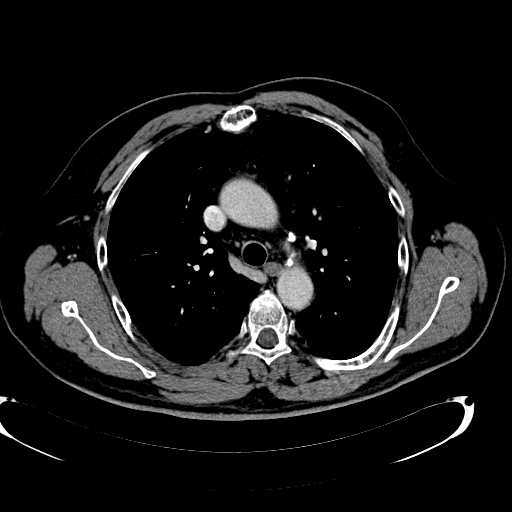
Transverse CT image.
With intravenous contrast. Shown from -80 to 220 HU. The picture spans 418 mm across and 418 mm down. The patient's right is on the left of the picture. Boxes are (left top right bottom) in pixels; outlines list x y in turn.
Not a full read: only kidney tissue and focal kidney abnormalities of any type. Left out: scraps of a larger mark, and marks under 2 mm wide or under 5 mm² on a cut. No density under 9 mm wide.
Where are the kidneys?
This slice is about 19 cm above the level of the kidneys and shows no kidney.
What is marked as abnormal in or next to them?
None.